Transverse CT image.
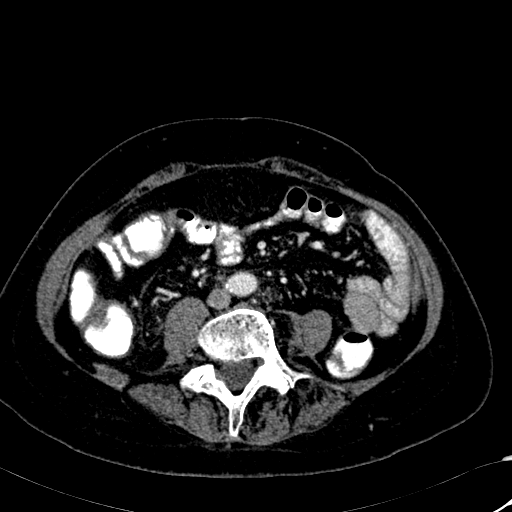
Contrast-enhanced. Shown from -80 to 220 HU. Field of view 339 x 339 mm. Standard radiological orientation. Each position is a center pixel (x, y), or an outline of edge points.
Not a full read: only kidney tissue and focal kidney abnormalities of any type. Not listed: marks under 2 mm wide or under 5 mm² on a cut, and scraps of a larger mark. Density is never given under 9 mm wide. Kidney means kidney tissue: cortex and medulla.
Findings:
The slice lies below the level of the kidney, by less than 3 cm; no kidney tissue is cut.